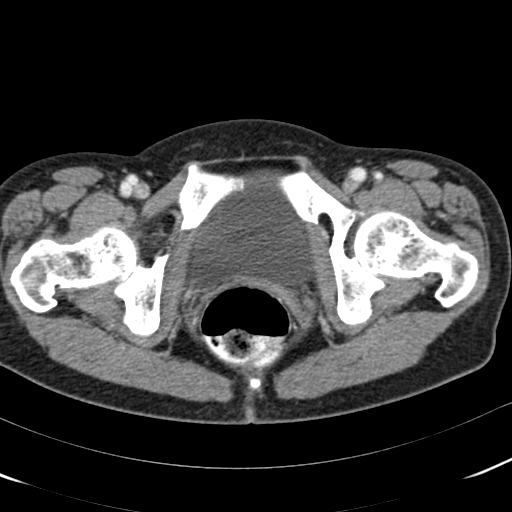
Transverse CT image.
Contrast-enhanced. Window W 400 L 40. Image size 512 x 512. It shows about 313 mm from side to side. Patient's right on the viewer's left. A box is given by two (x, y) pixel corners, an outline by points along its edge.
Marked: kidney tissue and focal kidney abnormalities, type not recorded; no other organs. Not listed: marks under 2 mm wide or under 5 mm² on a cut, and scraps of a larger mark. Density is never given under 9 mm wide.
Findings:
This slice is about 18 cm below the level of the kidneys and shows no kidney.